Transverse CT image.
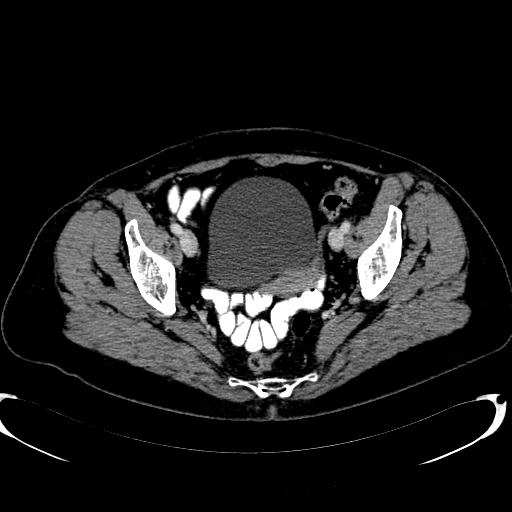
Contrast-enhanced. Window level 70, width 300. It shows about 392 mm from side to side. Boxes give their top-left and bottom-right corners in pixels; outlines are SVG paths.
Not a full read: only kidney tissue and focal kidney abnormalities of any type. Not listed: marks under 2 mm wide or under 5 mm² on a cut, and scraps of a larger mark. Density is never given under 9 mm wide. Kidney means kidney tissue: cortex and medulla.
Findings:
The slice lies below the level of the kidneys, by about 12 cm; no kidney tissue is cut.